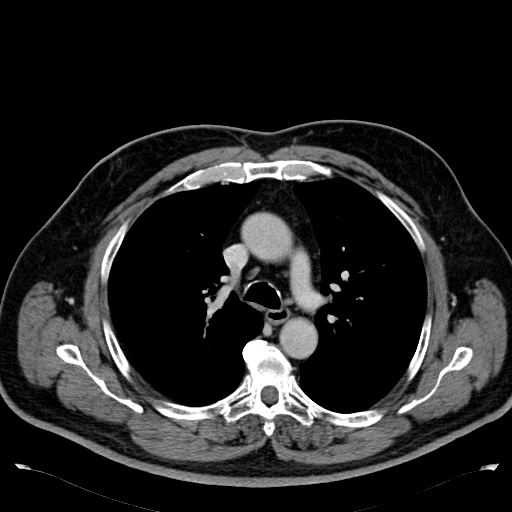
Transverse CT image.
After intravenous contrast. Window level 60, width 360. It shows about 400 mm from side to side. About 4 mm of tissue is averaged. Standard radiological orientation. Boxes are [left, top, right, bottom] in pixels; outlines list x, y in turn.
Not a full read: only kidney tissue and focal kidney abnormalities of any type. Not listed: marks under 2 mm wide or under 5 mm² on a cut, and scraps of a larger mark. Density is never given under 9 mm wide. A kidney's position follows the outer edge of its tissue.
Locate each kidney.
The slice lies above the level of the kidneys, by roughly 18 cm; no kidney tissue is cut.
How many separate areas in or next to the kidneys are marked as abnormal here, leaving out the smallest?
None.